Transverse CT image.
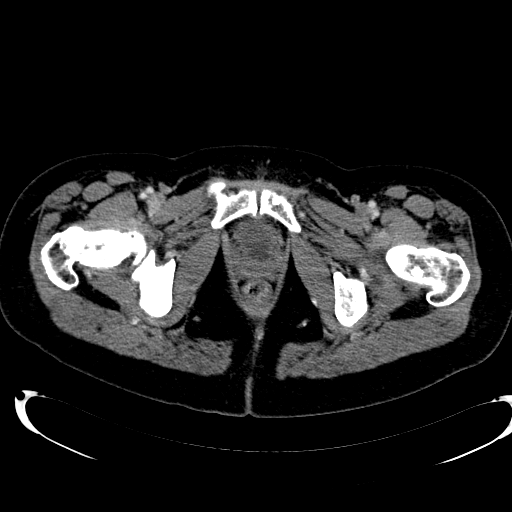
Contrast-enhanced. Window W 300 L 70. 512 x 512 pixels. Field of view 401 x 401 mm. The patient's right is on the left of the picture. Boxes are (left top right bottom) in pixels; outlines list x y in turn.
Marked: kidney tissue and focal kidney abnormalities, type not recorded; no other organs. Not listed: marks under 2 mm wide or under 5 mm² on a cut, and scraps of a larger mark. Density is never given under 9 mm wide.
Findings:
No kidney is on this slice, which lies about 16 cm below the level of the kidneys.